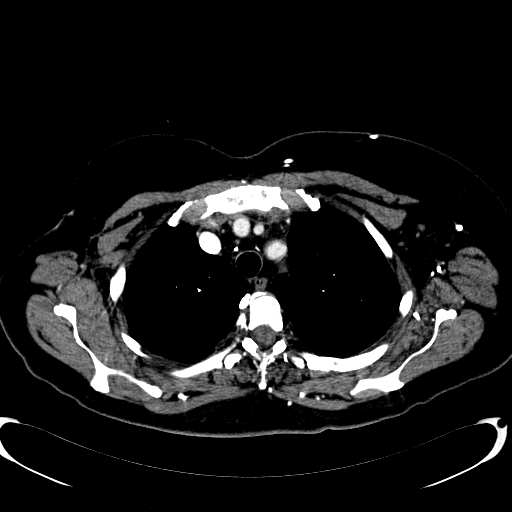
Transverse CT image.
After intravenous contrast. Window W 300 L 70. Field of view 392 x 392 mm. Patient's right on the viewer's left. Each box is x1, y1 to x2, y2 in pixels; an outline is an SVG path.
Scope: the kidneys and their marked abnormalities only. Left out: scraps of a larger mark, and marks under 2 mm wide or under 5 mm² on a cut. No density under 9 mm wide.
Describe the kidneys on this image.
The slice lies above the level of the kidneys, by about 24 cm; no kidney tissue is cut.